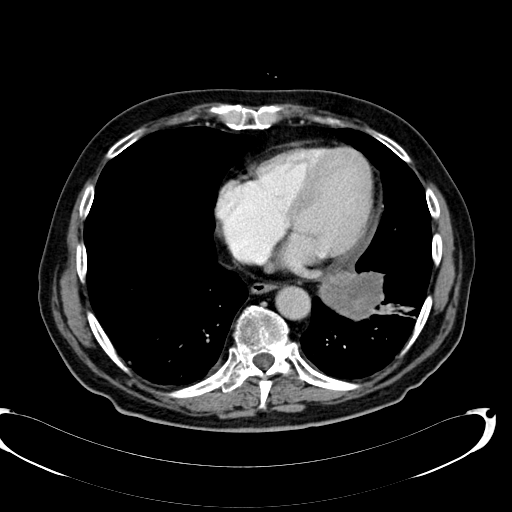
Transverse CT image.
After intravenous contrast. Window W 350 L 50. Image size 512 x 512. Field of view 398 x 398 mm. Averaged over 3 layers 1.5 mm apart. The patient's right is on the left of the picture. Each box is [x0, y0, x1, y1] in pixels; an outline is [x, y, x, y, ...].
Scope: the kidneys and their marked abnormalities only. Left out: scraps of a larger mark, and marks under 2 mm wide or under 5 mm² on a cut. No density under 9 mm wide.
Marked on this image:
No kidney is on this slice, which lies roughly 9 cm above the level of the kidneys.